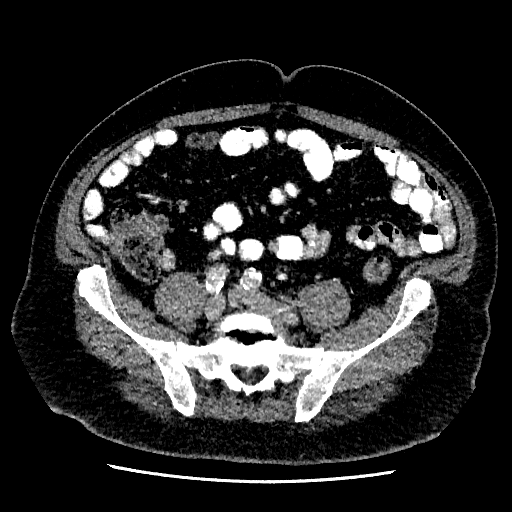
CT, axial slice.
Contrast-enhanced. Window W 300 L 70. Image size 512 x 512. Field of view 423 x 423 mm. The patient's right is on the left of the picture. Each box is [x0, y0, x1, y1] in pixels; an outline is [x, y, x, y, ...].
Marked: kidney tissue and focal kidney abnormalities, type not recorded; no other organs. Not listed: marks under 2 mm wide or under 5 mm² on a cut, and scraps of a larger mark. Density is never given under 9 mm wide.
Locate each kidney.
This slice is roughly 3 cm below the level of the kidneys and shows no kidney.
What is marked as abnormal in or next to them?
None.